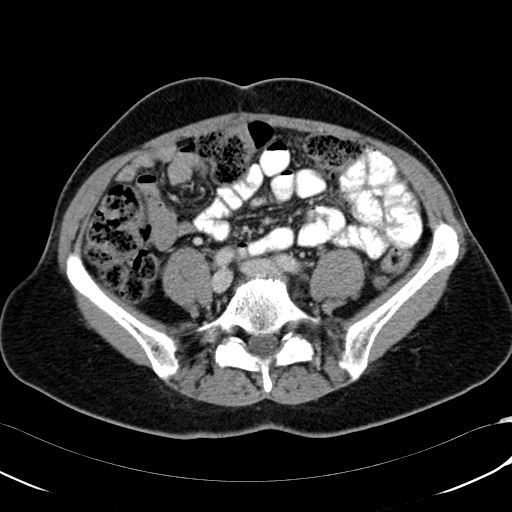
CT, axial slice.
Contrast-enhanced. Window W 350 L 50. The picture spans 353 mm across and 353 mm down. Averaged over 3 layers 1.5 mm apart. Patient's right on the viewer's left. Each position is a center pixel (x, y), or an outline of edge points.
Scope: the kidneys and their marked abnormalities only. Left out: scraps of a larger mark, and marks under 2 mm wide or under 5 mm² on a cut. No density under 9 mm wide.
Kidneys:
This slice is about 4 cm below the level of the kidneys and shows no kidney.